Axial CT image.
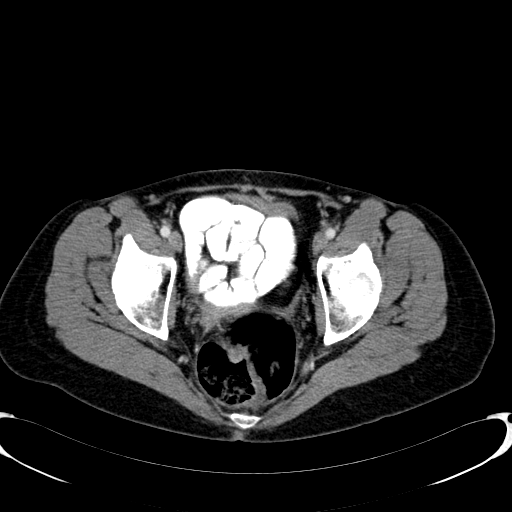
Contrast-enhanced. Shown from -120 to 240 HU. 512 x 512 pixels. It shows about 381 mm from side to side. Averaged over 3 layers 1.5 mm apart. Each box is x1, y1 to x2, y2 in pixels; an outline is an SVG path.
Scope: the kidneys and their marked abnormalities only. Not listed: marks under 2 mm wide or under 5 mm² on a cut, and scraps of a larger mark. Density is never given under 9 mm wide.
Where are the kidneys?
No kidney is on this slice, which lies about 16 cm below the level of the kidneys.
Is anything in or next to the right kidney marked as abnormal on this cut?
No.
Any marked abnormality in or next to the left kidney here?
No.